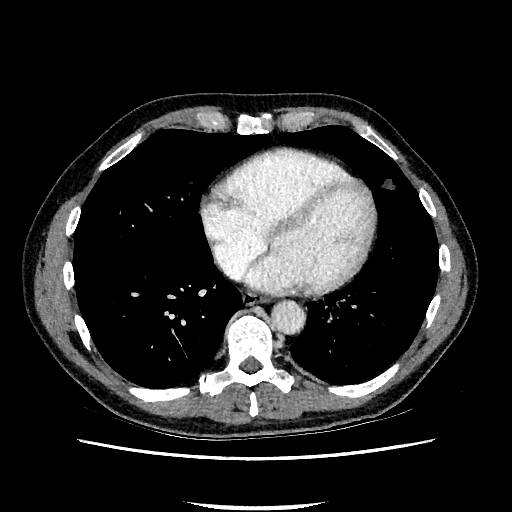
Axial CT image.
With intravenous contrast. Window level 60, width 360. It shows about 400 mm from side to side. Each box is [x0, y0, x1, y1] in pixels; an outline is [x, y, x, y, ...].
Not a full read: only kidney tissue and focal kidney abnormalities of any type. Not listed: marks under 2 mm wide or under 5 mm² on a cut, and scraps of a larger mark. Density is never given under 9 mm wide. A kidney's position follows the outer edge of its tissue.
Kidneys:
This slice is roughly 9 cm above the level of the kidneys and shows no kidney.